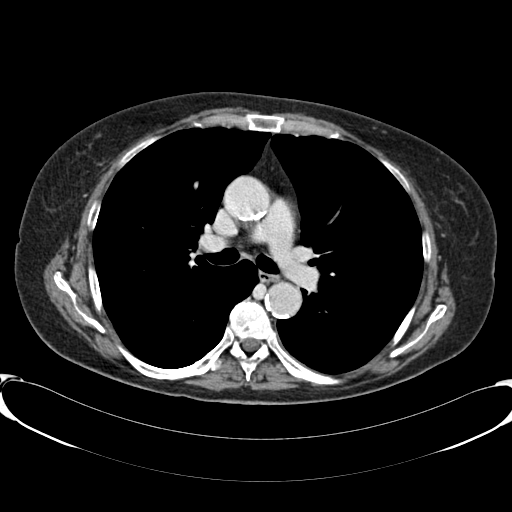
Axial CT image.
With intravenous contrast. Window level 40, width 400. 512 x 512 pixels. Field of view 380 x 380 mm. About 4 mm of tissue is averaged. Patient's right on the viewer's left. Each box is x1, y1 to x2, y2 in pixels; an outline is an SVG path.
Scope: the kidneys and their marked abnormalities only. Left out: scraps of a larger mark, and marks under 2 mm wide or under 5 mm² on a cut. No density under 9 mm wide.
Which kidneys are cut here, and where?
This slice is about 19 cm above the level of the kidney and shows no kidney.
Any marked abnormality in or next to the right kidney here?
No.
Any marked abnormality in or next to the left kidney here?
No.